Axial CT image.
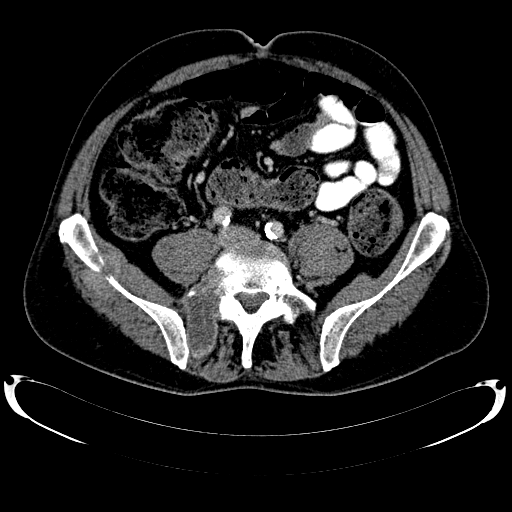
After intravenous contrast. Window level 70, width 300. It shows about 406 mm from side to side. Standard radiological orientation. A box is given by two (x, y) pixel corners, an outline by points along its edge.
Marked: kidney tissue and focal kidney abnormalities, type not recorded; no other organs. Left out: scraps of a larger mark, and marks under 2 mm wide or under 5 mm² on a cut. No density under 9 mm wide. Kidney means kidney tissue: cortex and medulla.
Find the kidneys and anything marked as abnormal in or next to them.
The slice lies below the level of the kidneys, by roughly 5 cm; no kidney tissue is cut.